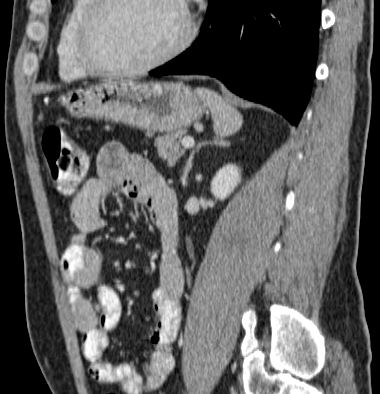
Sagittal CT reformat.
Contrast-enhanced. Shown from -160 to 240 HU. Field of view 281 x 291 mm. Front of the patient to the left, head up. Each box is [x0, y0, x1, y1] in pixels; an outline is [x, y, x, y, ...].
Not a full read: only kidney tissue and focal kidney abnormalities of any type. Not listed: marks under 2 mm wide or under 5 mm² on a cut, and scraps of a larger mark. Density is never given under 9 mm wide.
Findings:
Left kidney tissue: outline [224, 167, 237, 167, 238, 170, 242, 173, 242, 181, 230, 197, 225, 201, 217, 201, 210, 189, 211, 181, 213, 179, 214, 175, 220, 169, 222, 169].